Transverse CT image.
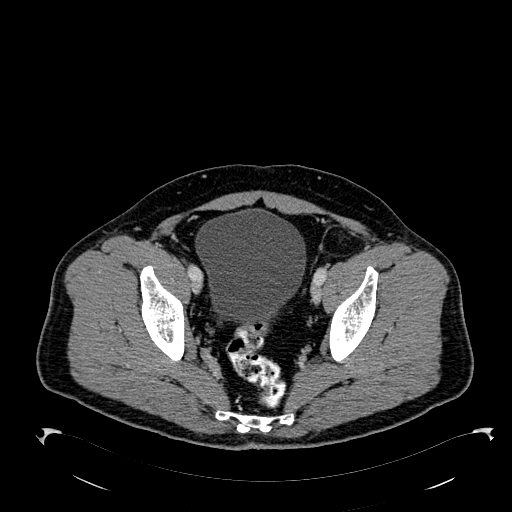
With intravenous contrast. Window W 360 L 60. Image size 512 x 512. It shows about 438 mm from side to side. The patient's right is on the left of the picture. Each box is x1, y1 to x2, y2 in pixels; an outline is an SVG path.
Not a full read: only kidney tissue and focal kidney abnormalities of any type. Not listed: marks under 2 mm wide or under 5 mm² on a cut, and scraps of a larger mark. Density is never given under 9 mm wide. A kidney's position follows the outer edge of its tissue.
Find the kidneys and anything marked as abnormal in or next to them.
The slice lies below the level of the kidneys, by roughly 12 cm; no kidney tissue is cut.